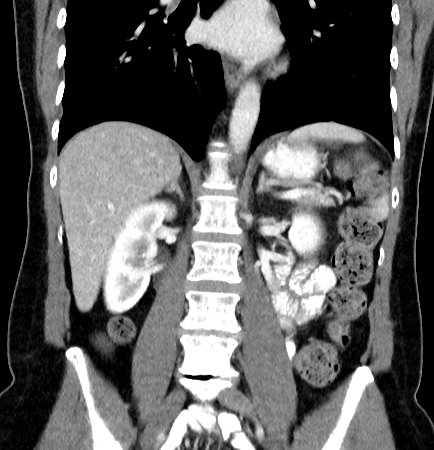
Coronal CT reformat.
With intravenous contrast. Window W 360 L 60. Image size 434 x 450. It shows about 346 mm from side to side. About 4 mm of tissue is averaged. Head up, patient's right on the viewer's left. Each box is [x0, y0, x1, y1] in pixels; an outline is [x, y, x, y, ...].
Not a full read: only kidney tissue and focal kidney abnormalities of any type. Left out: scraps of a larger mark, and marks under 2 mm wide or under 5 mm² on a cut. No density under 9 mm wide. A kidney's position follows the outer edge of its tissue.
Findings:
Right kidney tissue: [103, 199, 176, 315]. The left renal parenchyma is at [287, 211, 325, 256].
No focal abnormality is marked in either kidney on this image.